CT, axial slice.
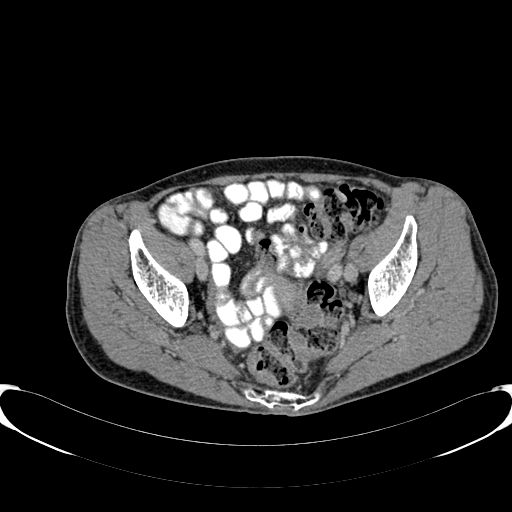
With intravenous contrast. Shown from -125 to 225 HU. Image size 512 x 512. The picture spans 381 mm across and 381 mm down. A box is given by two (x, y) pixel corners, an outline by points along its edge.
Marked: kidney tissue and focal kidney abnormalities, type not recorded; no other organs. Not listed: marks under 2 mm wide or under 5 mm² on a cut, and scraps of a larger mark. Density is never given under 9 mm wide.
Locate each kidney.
This slice is roughly 9 cm below the level of the kidneys and shows no kidney.
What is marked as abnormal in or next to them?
None.